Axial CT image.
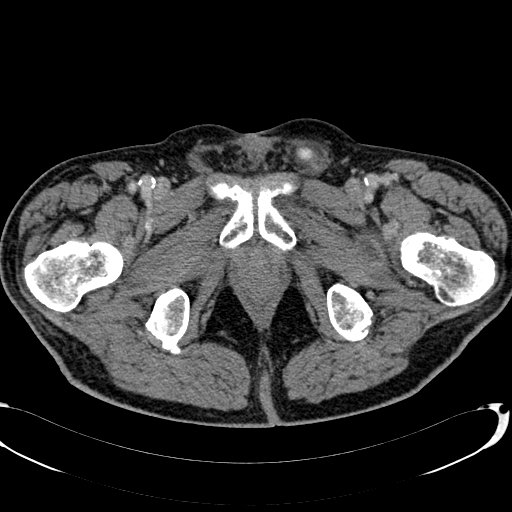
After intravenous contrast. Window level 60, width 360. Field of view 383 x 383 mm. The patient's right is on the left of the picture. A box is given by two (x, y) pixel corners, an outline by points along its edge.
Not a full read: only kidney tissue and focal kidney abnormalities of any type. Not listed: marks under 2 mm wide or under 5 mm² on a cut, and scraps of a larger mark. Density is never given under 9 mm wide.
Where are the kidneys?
No kidney is on this slice, which lies roughly 14 cm below the level of the kidneys.
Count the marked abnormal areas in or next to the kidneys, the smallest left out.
None.